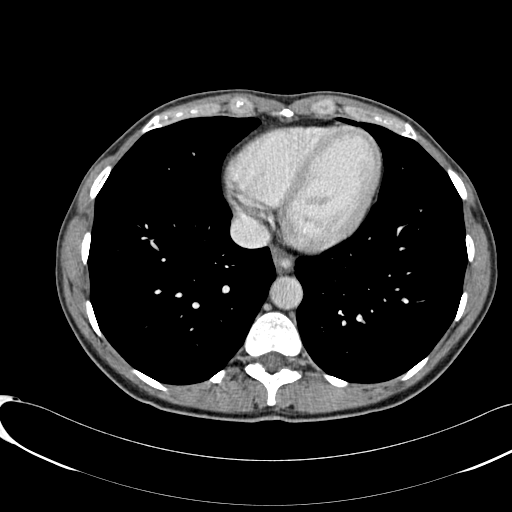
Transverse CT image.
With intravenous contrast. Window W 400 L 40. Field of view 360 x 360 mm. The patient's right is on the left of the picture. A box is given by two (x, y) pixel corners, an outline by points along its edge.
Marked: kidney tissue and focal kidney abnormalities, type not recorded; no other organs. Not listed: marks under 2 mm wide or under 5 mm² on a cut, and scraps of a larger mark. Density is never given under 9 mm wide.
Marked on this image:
No kidney is on this slice, which lies about 4 cm above the level of the kidneys.